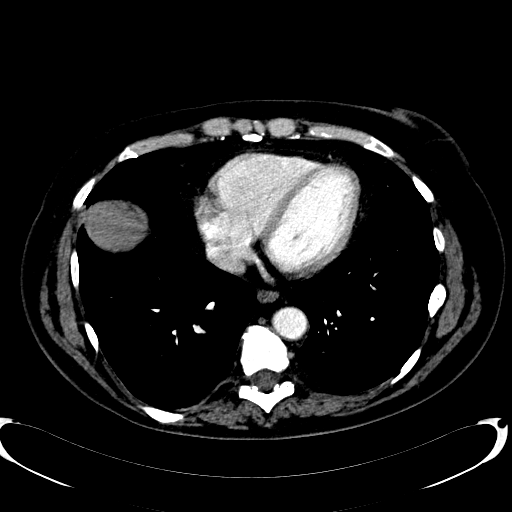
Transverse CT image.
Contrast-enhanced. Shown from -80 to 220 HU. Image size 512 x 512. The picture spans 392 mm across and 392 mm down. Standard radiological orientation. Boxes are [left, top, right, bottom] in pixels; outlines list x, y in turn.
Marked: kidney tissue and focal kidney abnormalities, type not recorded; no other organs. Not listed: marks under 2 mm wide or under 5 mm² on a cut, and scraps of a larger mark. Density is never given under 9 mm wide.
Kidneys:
The slice lies above the level of the kidneys, by roughly 10 cm; no kidney tissue is cut.